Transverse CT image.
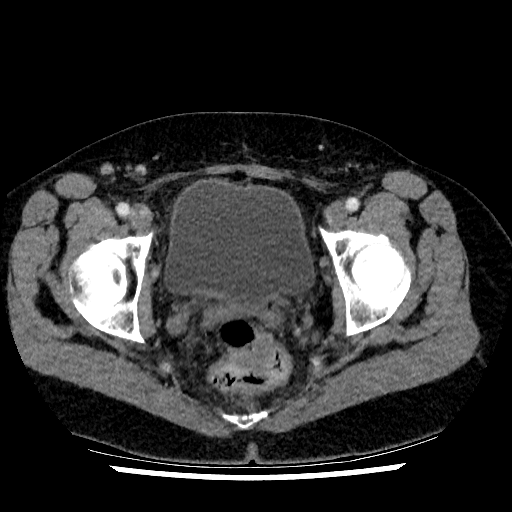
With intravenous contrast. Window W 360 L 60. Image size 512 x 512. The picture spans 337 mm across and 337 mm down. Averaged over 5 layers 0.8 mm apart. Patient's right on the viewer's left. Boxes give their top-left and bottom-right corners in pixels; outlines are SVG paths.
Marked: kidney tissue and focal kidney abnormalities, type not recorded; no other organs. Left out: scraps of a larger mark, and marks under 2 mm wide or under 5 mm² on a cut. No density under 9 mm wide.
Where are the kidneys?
The slice lies below the level of the kidneys, by about 16 cm; no kidney tissue is cut.
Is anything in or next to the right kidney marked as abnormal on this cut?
No.
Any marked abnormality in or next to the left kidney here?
No.